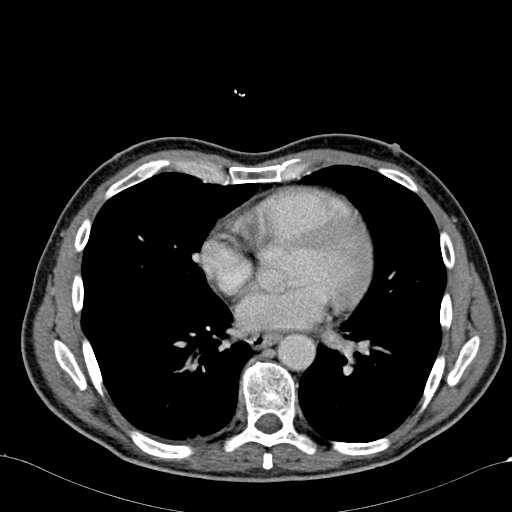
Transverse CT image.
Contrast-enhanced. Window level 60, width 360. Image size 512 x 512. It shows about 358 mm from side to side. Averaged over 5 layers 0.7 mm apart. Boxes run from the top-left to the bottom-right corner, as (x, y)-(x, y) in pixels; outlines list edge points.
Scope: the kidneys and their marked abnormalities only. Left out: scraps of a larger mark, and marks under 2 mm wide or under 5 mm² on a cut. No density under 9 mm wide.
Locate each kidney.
No kidney is on this slice, which lies about 11 cm above the level of the kidney.
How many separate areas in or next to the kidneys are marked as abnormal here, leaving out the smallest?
None.